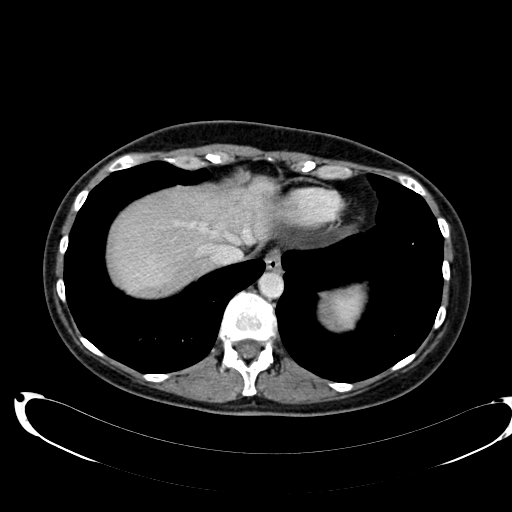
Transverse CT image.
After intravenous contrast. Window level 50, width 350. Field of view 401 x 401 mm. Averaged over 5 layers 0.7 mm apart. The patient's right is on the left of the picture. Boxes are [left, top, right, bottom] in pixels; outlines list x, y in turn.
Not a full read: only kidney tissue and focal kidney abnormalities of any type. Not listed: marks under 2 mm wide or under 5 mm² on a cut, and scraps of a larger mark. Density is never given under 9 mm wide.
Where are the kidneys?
This slice is roughly 4 cm above the level of the kidneys and shows no kidney.
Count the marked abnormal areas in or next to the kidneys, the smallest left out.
None.